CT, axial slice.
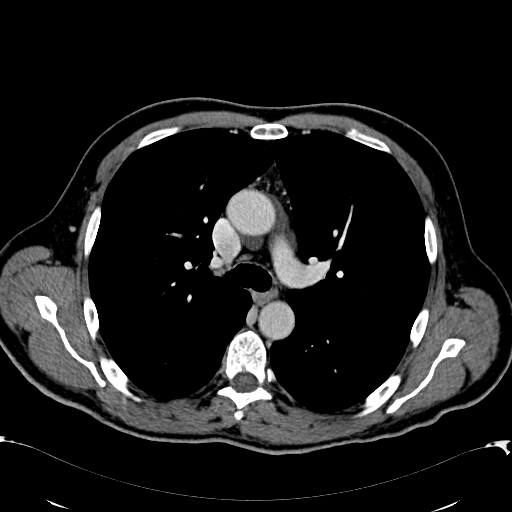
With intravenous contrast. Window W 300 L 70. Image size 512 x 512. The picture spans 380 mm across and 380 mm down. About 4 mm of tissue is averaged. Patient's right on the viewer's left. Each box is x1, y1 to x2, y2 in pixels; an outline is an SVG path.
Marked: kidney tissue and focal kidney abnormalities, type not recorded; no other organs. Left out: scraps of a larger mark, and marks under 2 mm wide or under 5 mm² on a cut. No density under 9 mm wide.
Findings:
No kidney is on this slice, which lies about 15 cm above the level of the kidneys.